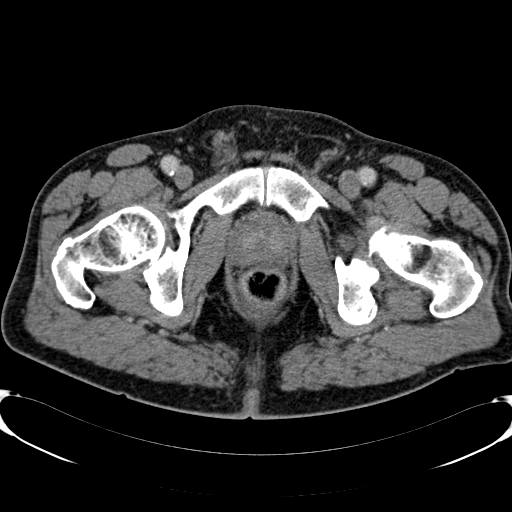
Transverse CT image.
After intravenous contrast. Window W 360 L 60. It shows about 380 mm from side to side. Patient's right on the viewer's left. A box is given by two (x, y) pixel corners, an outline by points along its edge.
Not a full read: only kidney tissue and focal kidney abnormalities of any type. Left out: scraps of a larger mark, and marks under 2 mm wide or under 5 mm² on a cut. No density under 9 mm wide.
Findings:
The slice lies below the level of the kidneys, by roughly 18 cm; no kidney tissue is cut.